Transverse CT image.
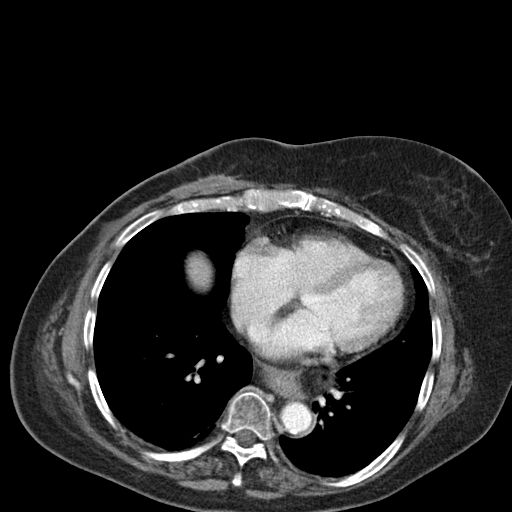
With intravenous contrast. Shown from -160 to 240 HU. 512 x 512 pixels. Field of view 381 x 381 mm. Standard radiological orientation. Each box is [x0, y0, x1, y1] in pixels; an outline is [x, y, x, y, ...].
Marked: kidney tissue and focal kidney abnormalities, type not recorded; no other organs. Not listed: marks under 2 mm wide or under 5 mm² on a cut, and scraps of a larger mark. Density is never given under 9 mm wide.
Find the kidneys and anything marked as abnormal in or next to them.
The slice lies above the level of the kidneys, by roughly 7 cm; no kidney tissue is cut.